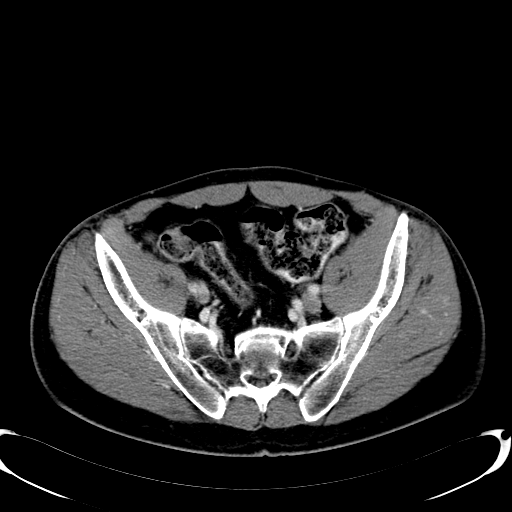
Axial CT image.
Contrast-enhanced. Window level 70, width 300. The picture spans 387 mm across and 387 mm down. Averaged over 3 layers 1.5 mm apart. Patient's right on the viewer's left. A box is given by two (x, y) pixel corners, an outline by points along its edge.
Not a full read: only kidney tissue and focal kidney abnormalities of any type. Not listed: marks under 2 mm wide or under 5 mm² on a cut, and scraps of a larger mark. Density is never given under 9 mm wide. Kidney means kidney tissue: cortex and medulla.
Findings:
The slice lies below the level of the kidney, by roughly 15 cm; no kidney tissue is cut.